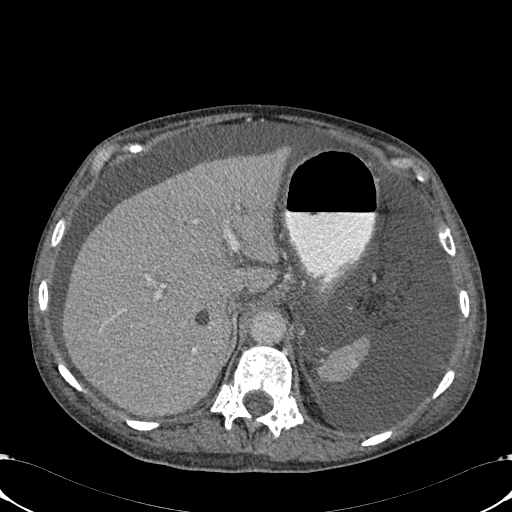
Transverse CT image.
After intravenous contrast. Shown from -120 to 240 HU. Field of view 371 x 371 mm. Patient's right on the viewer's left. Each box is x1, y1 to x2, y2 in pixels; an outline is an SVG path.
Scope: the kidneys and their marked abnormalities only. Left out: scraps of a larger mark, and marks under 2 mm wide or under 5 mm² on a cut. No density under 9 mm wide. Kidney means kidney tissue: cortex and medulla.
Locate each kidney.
No kidney is on this slice, which lies about 3 cm above the level of the kidneys.
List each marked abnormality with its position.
None.